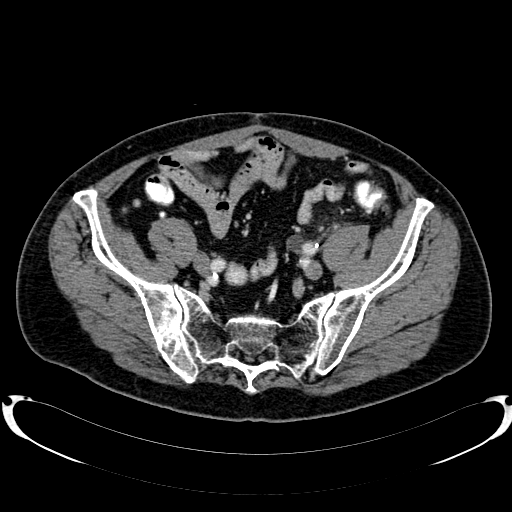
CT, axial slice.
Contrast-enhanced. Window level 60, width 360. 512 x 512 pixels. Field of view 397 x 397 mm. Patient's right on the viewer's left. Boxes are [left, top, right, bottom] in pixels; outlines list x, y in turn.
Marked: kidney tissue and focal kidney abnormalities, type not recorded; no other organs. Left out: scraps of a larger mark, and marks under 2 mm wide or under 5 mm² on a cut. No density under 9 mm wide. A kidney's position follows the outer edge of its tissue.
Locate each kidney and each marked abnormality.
No kidney is on this slice, which lies roughly 8 cm below the level of the kidneys.